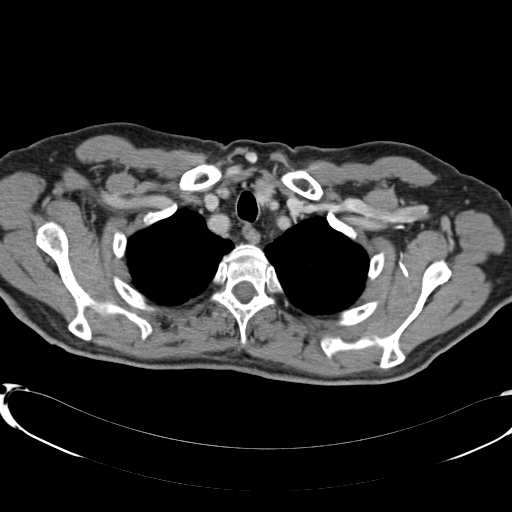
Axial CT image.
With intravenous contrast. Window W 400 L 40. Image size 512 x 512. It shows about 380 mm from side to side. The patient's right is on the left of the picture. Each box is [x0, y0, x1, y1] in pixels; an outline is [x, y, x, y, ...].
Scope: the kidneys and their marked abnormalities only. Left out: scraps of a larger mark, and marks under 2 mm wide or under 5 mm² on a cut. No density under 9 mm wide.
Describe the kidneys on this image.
No kidney is on this slice, which lies roughly 29 cm above the level of the kidney.